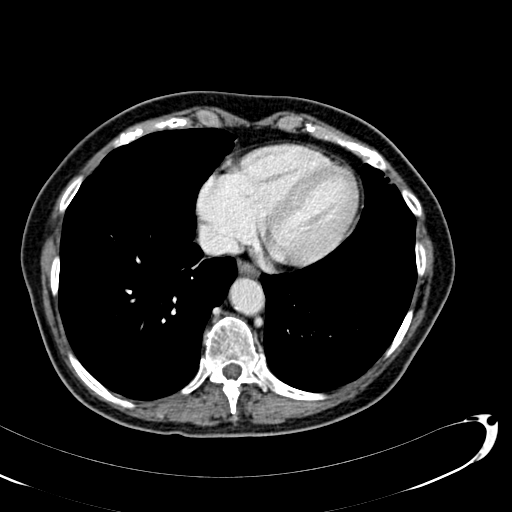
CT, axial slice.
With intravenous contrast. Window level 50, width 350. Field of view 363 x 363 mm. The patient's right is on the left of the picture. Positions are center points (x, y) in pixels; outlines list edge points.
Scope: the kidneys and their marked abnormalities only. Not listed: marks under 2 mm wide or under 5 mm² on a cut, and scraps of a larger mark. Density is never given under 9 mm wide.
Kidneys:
No kidney is on this slice, which lies about 7 cm above the level of the kidneys.